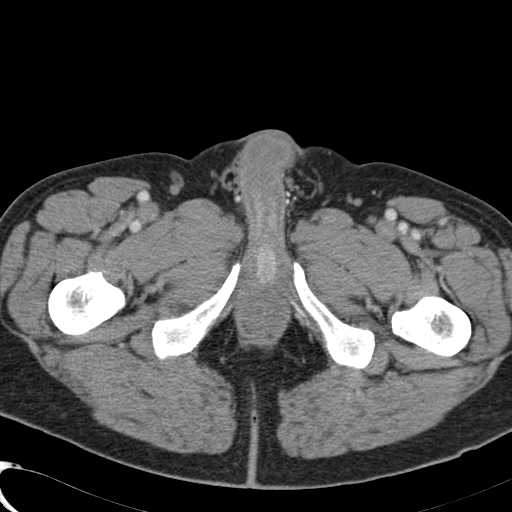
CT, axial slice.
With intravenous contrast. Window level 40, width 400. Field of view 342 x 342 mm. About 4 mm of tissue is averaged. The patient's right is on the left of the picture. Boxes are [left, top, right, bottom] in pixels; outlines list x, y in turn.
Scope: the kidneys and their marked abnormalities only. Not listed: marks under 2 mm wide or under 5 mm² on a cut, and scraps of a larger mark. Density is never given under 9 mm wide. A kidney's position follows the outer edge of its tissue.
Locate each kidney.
This slice is roughly 21 cm below the level of the kidneys and shows no kidney.
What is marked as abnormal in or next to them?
None.